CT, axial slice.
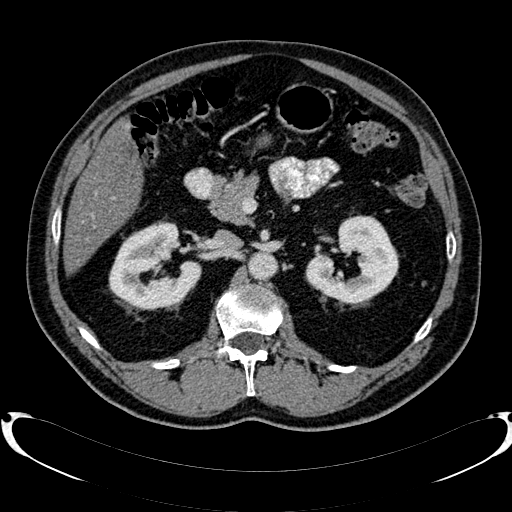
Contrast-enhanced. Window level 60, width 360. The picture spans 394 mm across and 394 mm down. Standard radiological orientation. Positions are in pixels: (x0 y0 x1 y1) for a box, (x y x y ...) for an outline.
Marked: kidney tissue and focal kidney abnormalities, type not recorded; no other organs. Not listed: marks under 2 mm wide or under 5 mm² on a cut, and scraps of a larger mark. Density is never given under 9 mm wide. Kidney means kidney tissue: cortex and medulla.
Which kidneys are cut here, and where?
The right renal parenchyma is at (107 220 204 312); the slice crosses its mid portion. Left kidney (304 215 400 305).
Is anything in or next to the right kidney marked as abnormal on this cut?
No. No focal abnormality is marked in the right kidney on this image.
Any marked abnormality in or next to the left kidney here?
No. No focal abnormality is marked in the left kidney on this image.